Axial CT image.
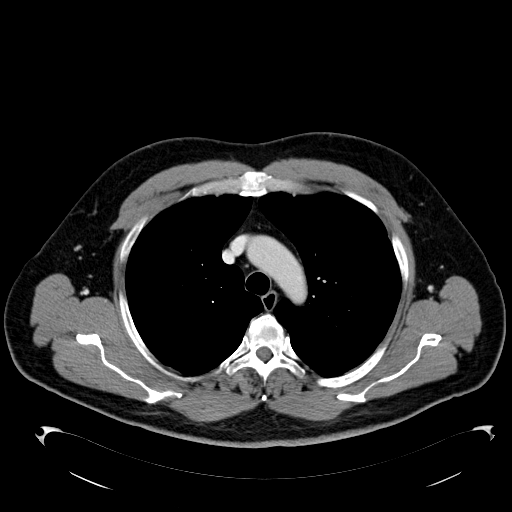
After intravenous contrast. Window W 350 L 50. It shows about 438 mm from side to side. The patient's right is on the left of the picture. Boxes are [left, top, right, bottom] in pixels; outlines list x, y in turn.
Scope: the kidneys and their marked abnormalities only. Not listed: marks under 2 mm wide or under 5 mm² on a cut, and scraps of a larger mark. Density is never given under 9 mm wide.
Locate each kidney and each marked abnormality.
No kidney is on this slice, which lies about 21 cm above the level of the kidneys.